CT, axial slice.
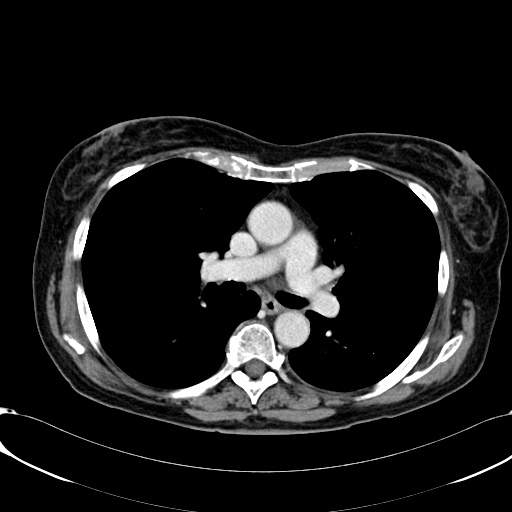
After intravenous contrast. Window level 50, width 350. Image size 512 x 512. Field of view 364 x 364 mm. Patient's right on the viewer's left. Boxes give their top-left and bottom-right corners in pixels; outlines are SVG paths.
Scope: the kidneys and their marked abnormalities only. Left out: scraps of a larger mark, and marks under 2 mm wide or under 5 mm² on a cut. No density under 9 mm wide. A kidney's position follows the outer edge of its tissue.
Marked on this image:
No kidney is on this slice, which lies roughly 17 cm above the level of the kidneys.